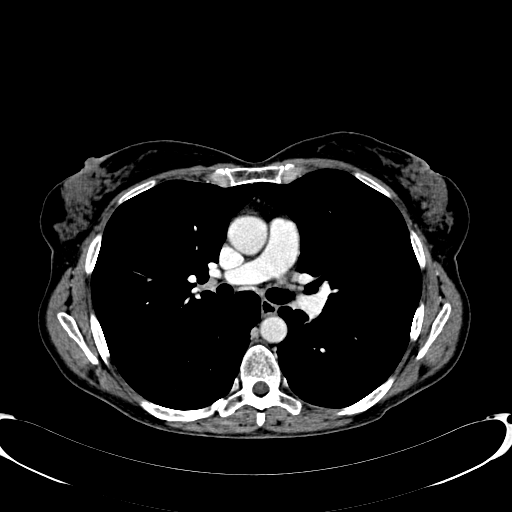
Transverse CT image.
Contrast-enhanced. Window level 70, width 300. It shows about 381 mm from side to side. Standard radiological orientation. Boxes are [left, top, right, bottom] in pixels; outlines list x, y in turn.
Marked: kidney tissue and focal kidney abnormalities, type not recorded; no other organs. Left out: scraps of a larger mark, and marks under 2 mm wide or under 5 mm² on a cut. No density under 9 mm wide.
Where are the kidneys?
The slice lies above the level of the kidneys, by roughly 15 cm; no kidney tissue is cut.
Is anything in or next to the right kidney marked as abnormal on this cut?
No.
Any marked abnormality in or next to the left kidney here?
No.